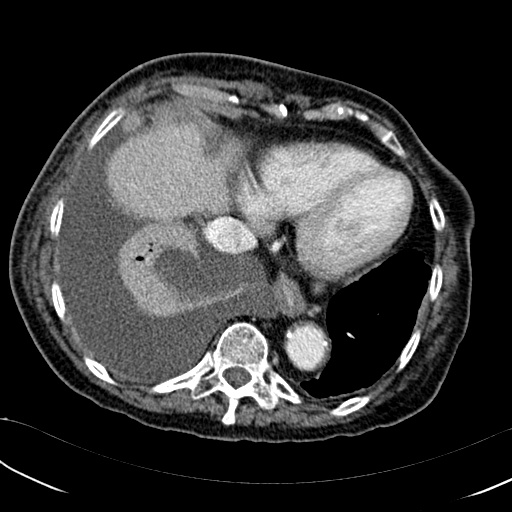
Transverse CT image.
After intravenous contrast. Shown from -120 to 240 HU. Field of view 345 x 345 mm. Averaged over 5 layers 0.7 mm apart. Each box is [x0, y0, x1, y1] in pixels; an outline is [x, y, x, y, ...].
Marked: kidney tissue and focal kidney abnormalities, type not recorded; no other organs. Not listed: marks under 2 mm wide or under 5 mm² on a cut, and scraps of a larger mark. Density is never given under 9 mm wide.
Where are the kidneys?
This slice is roughly 4 cm above the level of the kidney and shows no kidney.
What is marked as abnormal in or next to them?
None.